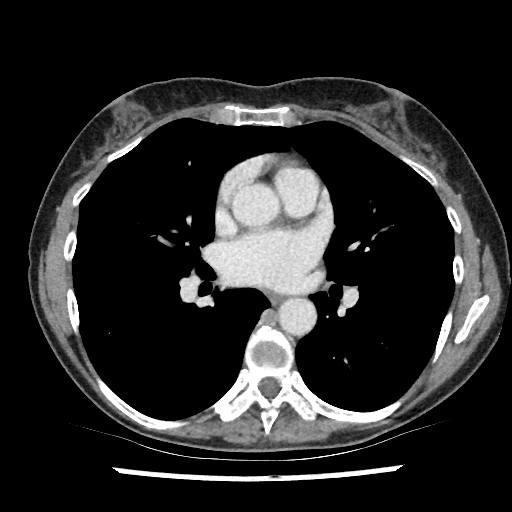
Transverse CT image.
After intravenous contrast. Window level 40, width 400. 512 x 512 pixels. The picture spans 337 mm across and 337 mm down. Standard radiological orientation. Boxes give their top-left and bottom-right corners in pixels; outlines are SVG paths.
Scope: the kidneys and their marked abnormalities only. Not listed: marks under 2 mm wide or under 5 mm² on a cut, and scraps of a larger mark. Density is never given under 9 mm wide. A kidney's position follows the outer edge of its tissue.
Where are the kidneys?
No kidney is on this slice, which lies roughly 12 cm above the level of the kidneys.
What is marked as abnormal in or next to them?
None.